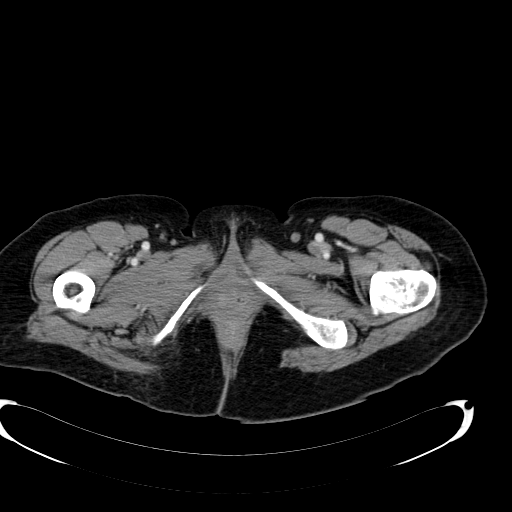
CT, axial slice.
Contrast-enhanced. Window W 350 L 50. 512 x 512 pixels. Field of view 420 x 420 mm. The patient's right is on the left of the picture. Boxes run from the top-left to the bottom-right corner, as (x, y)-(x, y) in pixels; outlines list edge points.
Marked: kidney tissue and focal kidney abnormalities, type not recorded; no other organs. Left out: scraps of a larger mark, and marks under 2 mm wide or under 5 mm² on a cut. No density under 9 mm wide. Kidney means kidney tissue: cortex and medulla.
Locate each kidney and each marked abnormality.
This slice is about 24 cm below the level of the kidneys and shows no kidney.